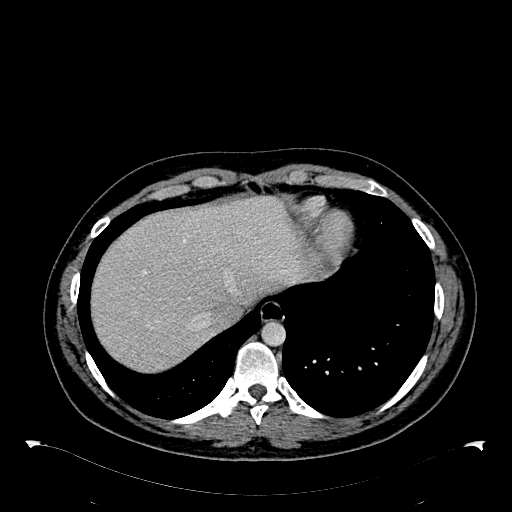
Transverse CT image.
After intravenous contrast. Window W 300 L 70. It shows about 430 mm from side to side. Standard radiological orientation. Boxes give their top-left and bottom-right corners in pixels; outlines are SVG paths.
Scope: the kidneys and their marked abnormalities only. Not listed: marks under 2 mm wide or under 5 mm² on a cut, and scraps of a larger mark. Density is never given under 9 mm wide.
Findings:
No kidney is on this slice, which lies about 6 cm above the level of the kidneys.